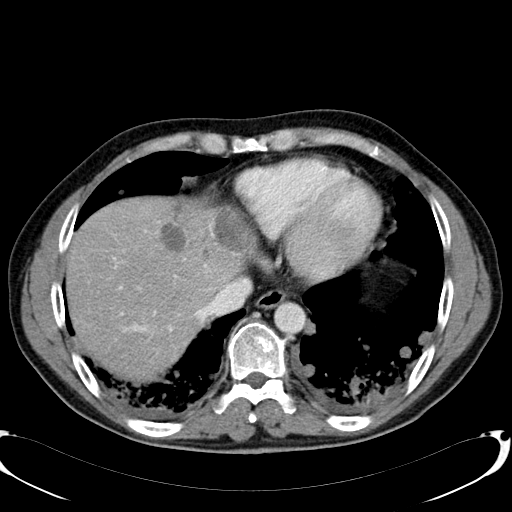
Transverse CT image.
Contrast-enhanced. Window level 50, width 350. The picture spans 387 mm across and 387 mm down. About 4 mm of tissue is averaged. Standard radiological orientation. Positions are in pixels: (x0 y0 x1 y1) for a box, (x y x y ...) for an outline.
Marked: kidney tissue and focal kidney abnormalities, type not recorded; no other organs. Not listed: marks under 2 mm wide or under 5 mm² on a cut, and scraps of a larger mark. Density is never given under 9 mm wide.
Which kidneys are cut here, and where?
The slice lies above the level of the kidney, by roughly 6 cm; no kidney tissue is cut.
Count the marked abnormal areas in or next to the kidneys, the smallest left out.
None.